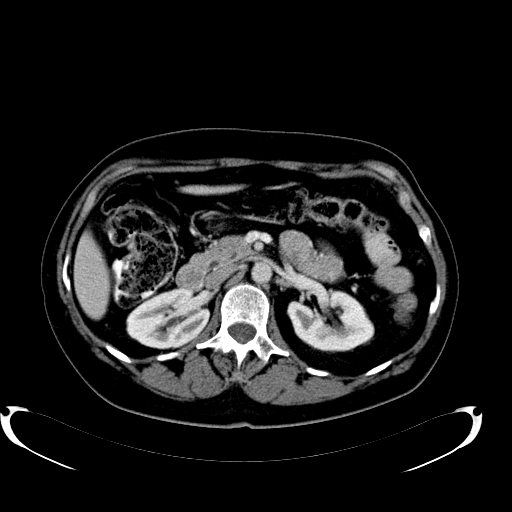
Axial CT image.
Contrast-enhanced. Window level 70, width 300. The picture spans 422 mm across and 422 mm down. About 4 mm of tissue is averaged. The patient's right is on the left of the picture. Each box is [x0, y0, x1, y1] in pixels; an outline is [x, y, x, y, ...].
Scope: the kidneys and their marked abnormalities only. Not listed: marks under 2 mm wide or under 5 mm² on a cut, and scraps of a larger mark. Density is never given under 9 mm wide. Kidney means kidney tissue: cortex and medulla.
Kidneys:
Right kidney tissue: [125, 287, 212, 351]; the slice crosses its mid portion. The left renal parenchyma is at [286, 289, 376, 353]; the slice crosses its mid portion.
No focal lesion is recorded in either kidney on this cut.